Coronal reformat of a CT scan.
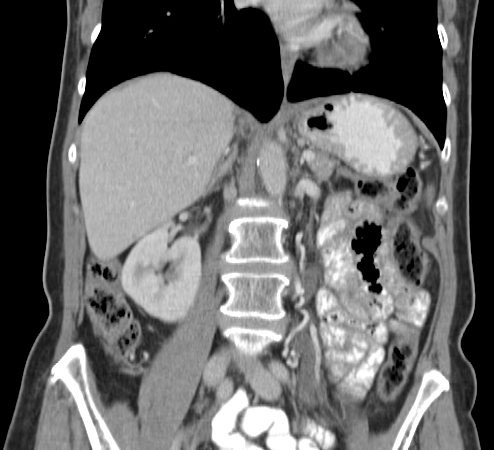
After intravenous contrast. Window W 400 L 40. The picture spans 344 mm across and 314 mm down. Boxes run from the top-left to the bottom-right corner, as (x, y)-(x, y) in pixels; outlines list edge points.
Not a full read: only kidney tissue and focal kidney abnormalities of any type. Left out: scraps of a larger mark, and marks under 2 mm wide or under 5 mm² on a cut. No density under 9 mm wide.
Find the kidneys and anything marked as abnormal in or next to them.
The right renal parenchyma is at (119, 218)-(203, 323). No left kidney on this image.
No focal abnormality is marked in the right kidney on this image.